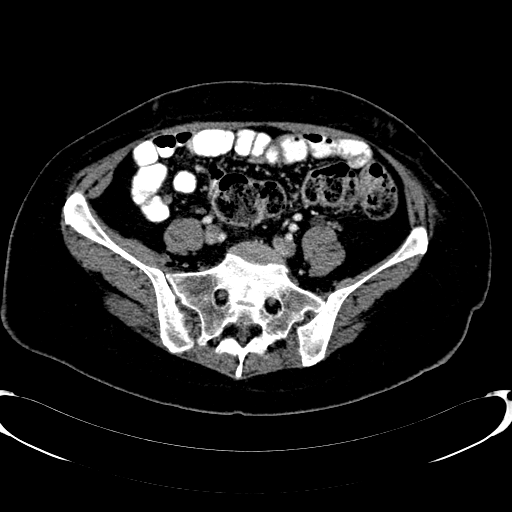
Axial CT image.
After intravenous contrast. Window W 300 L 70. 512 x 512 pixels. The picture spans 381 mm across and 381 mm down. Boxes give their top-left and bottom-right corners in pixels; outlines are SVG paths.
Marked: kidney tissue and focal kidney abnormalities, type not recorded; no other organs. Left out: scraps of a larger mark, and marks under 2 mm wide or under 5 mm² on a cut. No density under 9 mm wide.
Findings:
This slice is about 6 cm below the level of the kidneys and shows no kidney.